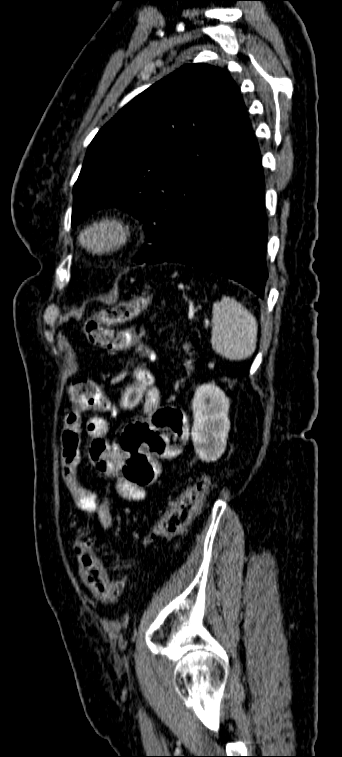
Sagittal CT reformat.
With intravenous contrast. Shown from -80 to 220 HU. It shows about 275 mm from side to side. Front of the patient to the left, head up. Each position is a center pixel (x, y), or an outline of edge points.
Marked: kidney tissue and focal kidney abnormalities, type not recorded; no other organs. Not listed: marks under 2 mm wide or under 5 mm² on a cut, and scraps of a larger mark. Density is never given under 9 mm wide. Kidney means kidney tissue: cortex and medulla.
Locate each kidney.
Left kidney tissue: outline (206, 384) (214, 384) (218, 386) (224, 391) (227, 398) (230, 401) (230, 431) (227, 436) (226, 443) (223, 445) (223, 448) (225, 450) (220, 459) (215, 462) (205, 462) (201, 460) (196, 452) (194, 443) (191, 441) (194, 420) (194, 395) (199, 386) (204, 386).
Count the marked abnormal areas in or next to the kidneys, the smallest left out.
Two.
Left renal abnormality, at center (208, 401); under 5 mm on this cut.
Abnormality of the left kidney, at center (225, 446); smaller than 5 mm in this plane.